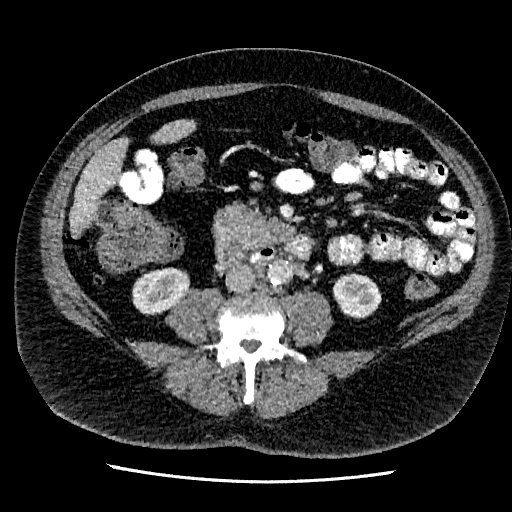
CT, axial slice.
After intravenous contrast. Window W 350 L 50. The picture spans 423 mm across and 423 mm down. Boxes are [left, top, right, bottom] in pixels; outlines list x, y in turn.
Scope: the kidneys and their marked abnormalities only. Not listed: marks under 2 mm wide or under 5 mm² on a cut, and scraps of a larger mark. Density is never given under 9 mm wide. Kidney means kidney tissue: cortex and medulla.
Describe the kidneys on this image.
The right renal parenchyma is at [132, 267, 190, 316]; the slice crosses its lower third. Left kidney tissue: [331, 272, 384, 320]; the slice crosses its lower third.
No focal lesion is recorded in either kidney on this cut.